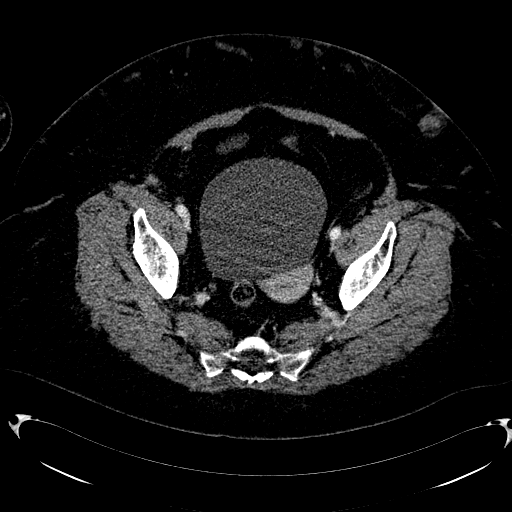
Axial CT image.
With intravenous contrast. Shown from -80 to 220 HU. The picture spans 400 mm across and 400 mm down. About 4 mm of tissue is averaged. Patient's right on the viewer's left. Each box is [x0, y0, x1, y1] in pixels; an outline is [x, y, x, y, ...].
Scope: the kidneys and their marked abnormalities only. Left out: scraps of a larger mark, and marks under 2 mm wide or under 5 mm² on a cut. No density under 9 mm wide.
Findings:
The slice lies below the level of the kidneys, by roughly 9 cm; no kidney tissue is cut.